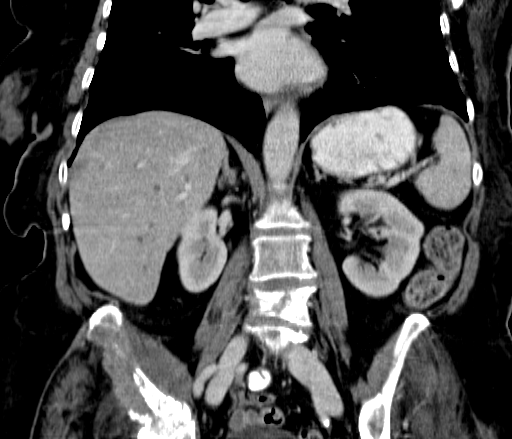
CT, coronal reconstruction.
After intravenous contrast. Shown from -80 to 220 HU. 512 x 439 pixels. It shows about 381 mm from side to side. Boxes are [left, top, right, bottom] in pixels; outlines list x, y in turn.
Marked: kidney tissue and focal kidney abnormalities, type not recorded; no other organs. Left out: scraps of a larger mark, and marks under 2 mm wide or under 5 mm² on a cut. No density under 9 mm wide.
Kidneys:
Right kidney tissue: [176, 206, 229, 294]. The left renal parenchyma is at [337, 187, 425, 298].
The left kidney shows no marked focal abnormality here.